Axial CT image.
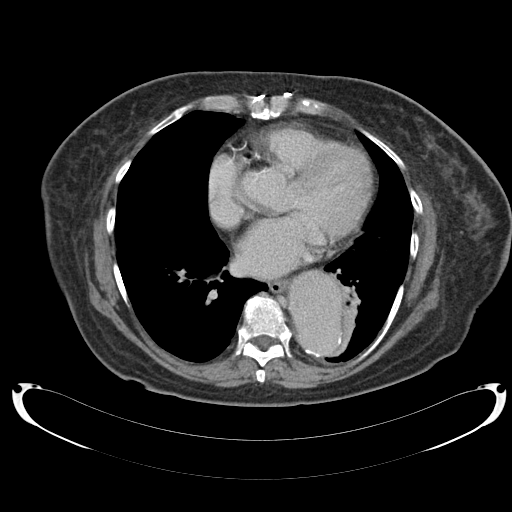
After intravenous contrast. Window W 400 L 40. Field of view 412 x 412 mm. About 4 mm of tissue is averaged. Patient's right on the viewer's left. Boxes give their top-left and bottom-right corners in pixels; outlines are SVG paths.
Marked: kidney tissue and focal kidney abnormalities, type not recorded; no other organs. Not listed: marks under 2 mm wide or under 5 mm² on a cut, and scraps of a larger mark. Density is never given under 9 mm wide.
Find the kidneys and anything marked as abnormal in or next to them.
This slice is roughly 10 cm above the level of the kidneys and shows no kidney.